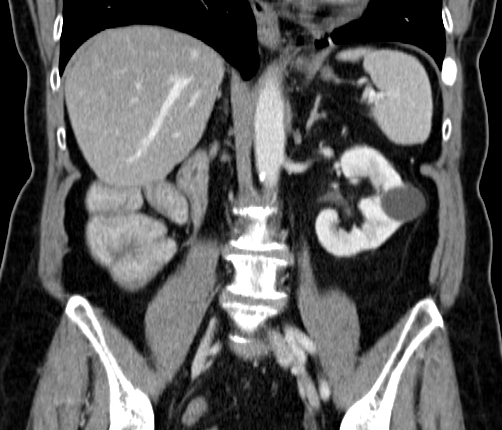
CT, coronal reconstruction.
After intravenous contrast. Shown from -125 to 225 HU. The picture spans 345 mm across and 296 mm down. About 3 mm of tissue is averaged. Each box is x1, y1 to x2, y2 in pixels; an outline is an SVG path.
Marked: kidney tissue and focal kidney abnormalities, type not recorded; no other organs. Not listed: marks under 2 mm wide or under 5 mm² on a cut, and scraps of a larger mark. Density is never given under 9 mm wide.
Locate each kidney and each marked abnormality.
There is no right kidney. Left kidney tissue: outline M359 145L370 146L382 153L404 181L402 185H398L391 190L387 192H382L380 194L381 206L385 213L394 220H399L402 223L385 242L376 249H364L358 253L351 255H336L328 251L320 240L316 232V219L322 209H334L338 214L340 221V229L342 231L348 233L352 231H359L363 228L362 226L364 217L360 201L363 198L372 197L373 193L370 182L368 179H356L354 177H350L342 170V157L344 153L349 148Z.
- 32 x 29 mm focal lesion of the left kidney, lateral part, at x1=379 y1=180 x2=427 y2=224; attenuation near 5 HU, near water density.